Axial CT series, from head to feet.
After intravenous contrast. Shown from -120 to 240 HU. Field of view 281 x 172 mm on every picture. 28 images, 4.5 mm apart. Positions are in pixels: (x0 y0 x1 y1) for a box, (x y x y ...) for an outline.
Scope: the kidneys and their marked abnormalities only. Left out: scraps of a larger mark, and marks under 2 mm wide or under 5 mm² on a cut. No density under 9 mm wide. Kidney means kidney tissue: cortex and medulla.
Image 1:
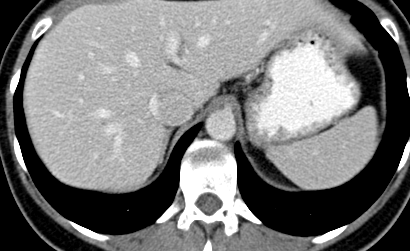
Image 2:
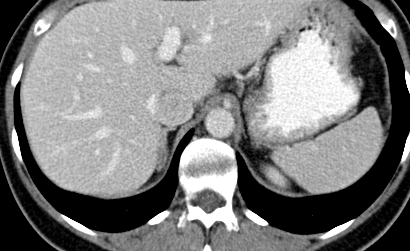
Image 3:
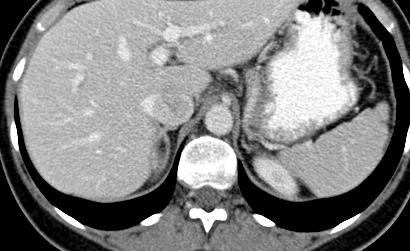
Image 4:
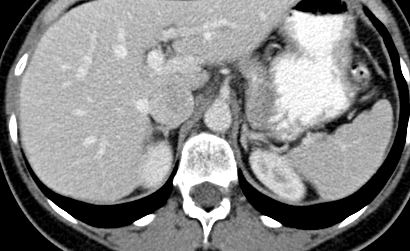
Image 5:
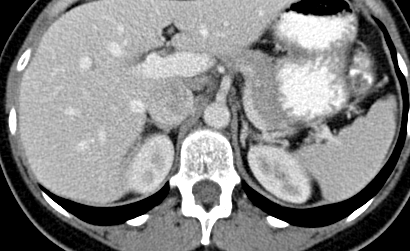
Left kidney: first seen on image 2. The right kidney comes into view on image 3. On image 5, right kidney (125 132 176 195) and left kidney (246 143 314 205). Images 1 to 5: no focal abnormality recorded.
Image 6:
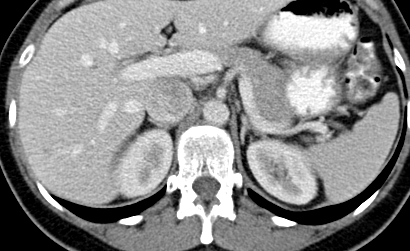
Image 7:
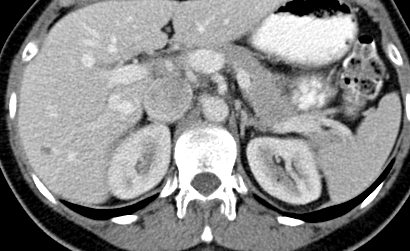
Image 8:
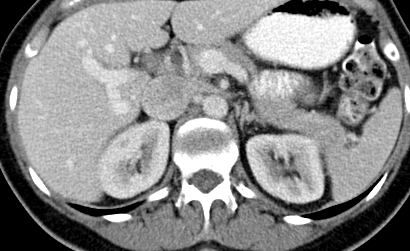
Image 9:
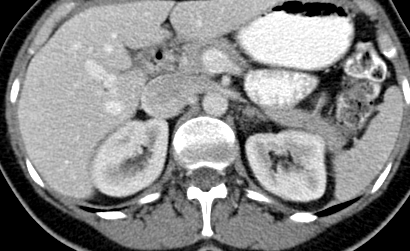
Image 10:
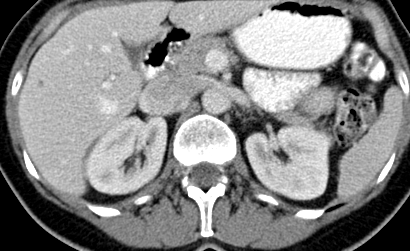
Image 10: right kidney (84 115 168 197) and left kidney (243 125 331 202).
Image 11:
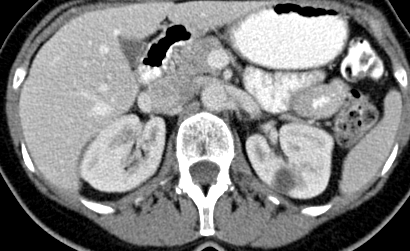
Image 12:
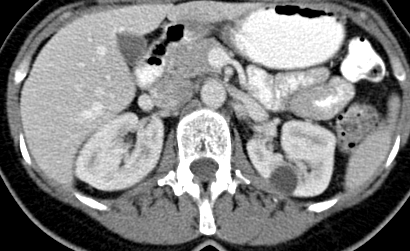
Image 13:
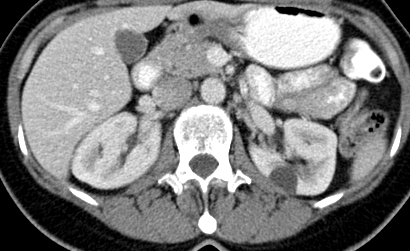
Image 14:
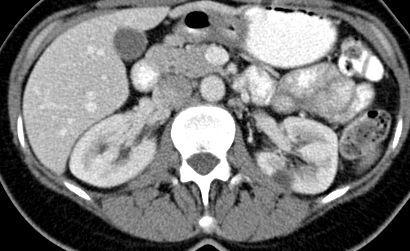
On image 14, right kidney (68 111 158 189) and left kidney outline (291 117 303 117 314 120 327 126 337 135 338 162 336 174 332 184 328 189 318 194 304 194 293 191 293 179 287 171 279 170 269 175 258 164 256 153 259 151 270 151 276 152 285 162 294 169 297 169 306 165 307 163 300 157 297 146 284 131 284 120). The left kidney shows a focal abnormality that goes on past image 14.
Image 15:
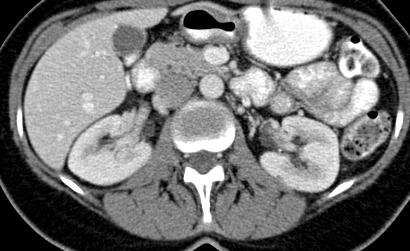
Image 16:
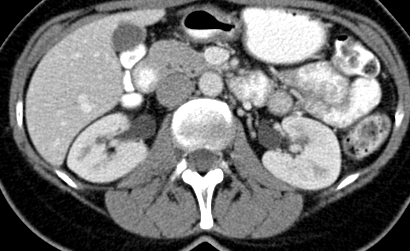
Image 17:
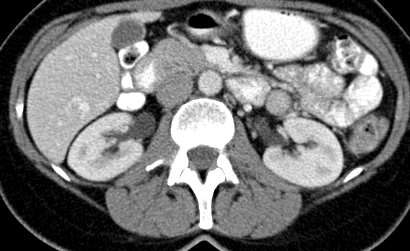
Image 15: right kidney (66 110 152 187) and left kidney (259 114 341 194). Focal abnormality of the left kidney, posteromedial part, at the junction of the interpolar region and upper pole, 2.1 x 1.8 cm, on images 11 to 15, widest on image 12 at (268 165 299 196); average density 10 HU, close to water in density, darker than the nearby kidney tissue (about 140 HU).
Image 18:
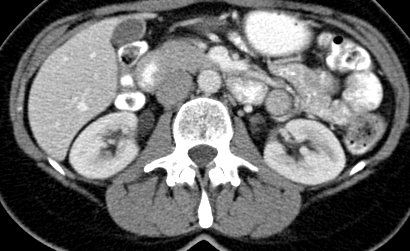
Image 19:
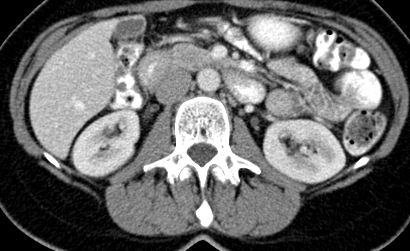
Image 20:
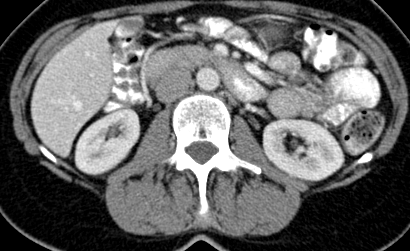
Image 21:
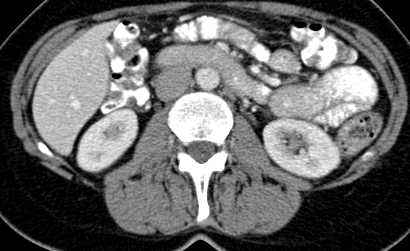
On image 19, right kidney (71 108 141 178) and left kidney (262 118 348 185). No focal abnormality is marked on images 18 to 21.
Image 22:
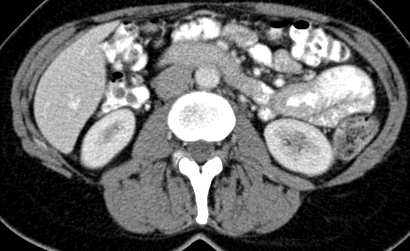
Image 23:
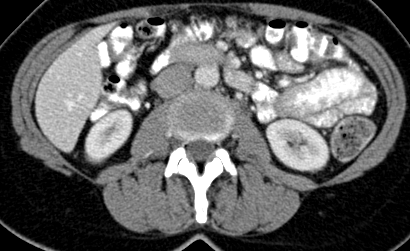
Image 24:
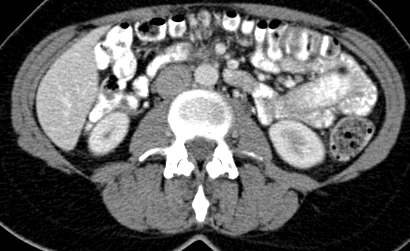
Image 23: right kidney (84 108 135 165) and left kidney (263 117 332 173). Images 22 to 24: no focal abnormality recorded.
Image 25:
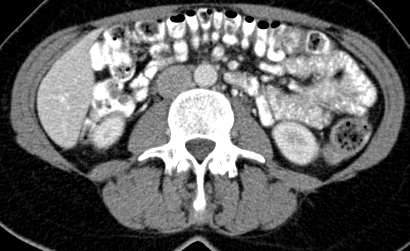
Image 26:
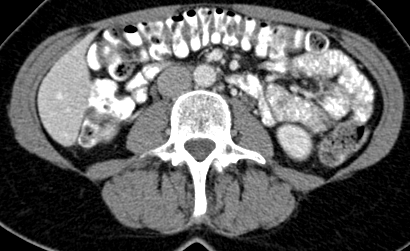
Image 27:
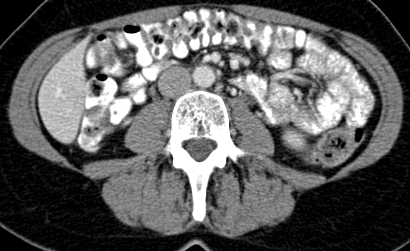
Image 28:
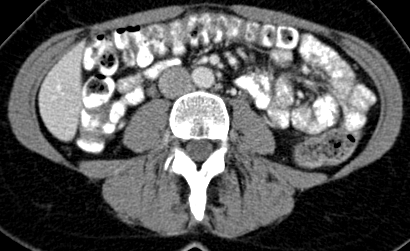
Image 26: right kidney (97 121 119 143) and left kidney (275 123 314 162). Images 25 to 28: no focal abnormality recorded. Right kidney: last seen on image 26. The left kidney ends on image 27.
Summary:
Right kidney: about 11.5 cm long, about 140 mL of kidney tissue, no marked focal abnormalities.
Left kidney: about 12 cm long, about 160 mL of kidney tissue, one marked focal abnormality.